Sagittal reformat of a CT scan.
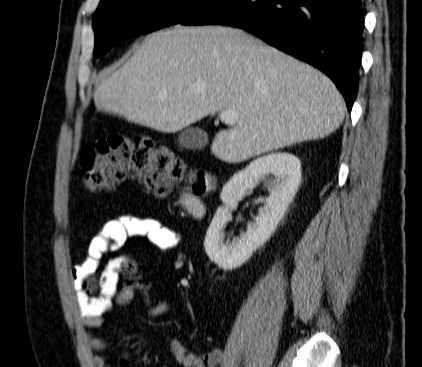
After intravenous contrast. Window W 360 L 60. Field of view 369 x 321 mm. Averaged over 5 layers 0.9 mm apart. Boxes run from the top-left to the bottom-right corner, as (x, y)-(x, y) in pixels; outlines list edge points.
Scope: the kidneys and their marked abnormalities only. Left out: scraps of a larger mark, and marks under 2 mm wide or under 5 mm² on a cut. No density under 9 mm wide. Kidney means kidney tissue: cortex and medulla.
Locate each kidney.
Right kidney tissue: (202, 150)-(303, 273).
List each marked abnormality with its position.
No focal abnormality is marked in the right kidney on this image.